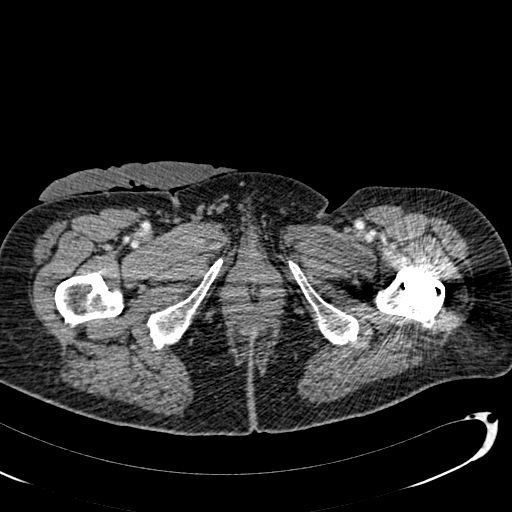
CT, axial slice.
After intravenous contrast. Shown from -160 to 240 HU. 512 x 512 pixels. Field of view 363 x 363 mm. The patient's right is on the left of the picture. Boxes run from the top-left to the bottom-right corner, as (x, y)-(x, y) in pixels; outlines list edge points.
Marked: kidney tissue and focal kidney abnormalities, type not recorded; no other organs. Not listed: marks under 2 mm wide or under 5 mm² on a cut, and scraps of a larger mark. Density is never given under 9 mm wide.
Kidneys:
This slice is roughly 18 cm below the level of the kidneys and shows no kidney.